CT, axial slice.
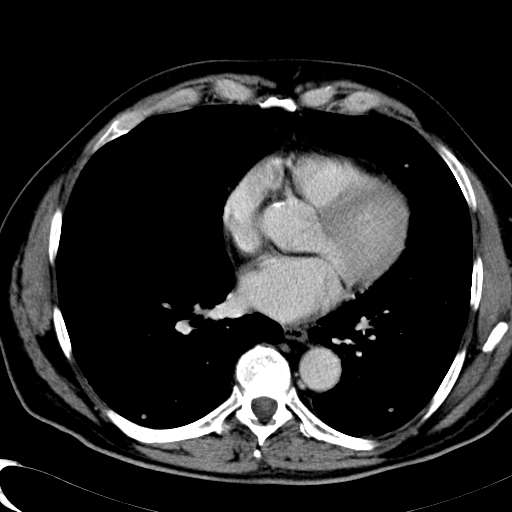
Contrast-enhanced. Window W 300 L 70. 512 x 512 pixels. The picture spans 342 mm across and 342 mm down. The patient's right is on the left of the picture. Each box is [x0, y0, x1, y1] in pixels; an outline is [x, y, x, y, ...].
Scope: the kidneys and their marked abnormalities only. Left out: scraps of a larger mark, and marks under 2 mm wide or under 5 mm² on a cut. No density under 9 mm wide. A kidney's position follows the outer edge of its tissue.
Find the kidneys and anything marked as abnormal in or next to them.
No kidney is on this slice, which lies about 11 cm above the level of the kidneys.